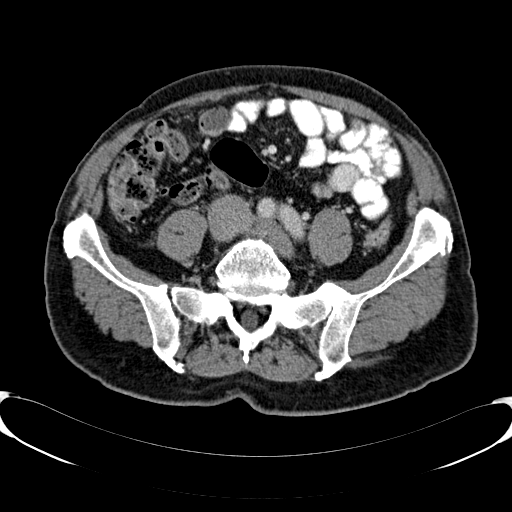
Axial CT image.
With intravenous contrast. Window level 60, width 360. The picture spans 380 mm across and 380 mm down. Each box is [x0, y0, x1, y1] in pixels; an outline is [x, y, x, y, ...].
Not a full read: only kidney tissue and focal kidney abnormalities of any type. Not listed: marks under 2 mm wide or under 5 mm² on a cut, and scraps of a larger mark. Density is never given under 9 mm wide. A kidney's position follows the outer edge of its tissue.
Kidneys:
No kidney is on this slice, which lies roughly 4 cm below the level of the kidneys.